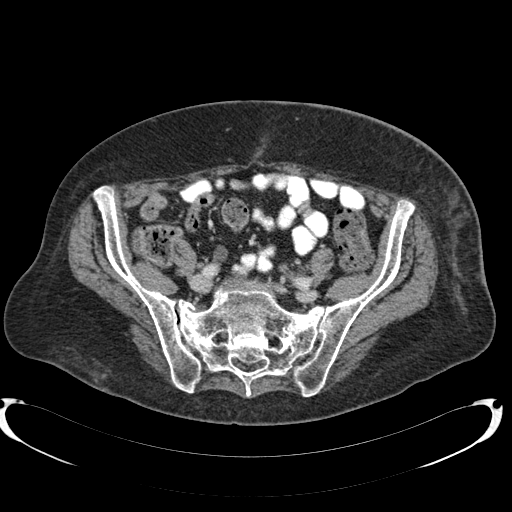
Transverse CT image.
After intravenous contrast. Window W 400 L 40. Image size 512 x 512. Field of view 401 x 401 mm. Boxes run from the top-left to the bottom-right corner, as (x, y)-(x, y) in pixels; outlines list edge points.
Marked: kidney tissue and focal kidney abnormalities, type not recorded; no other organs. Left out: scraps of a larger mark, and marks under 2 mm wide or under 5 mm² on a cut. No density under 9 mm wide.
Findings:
The slice lies below the level of the kidneys, by about 6 cm; no kidney tissue is cut.